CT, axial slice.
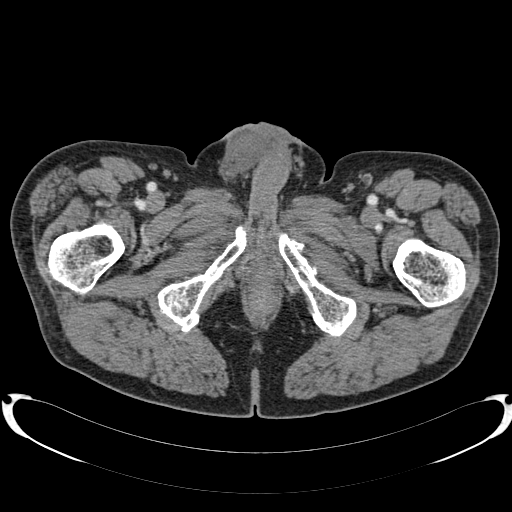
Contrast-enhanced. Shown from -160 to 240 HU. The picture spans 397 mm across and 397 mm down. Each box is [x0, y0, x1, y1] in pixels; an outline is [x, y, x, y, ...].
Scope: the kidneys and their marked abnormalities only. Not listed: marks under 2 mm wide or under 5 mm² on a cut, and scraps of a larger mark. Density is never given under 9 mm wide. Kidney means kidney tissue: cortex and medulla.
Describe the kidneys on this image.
No kidney is on this slice, which lies about 21 cm below the level of the kidneys.